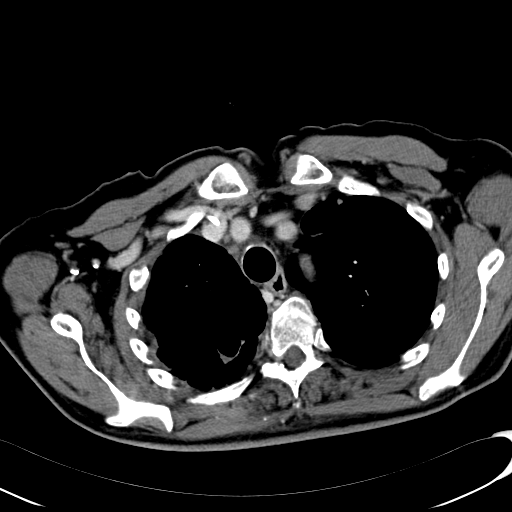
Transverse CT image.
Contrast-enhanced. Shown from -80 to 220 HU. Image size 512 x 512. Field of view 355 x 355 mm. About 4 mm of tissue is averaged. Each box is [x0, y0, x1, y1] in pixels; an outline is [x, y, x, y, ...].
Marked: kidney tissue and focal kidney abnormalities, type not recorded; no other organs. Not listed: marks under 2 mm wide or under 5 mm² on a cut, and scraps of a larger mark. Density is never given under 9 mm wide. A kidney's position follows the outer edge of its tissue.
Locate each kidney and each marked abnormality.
The slice lies above the level of the kidneys, by about 21 cm; no kidney tissue is cut.